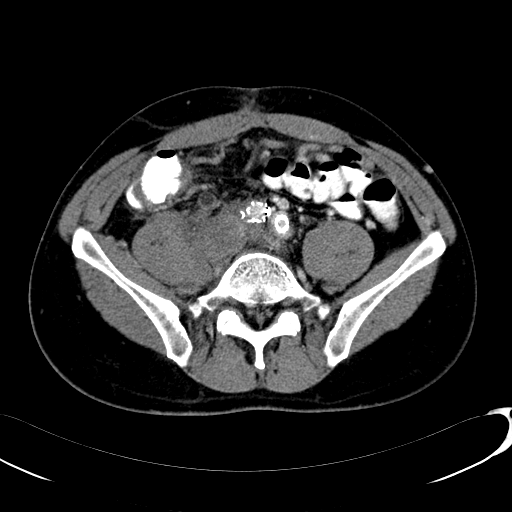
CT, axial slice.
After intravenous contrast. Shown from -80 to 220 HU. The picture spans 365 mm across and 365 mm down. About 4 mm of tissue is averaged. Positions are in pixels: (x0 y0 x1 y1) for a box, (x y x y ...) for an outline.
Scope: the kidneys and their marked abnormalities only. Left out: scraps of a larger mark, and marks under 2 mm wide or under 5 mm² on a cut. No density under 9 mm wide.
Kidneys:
The slice lies below the level of the kidneys, by roughly 6 cm; no kidney tissue is cut.